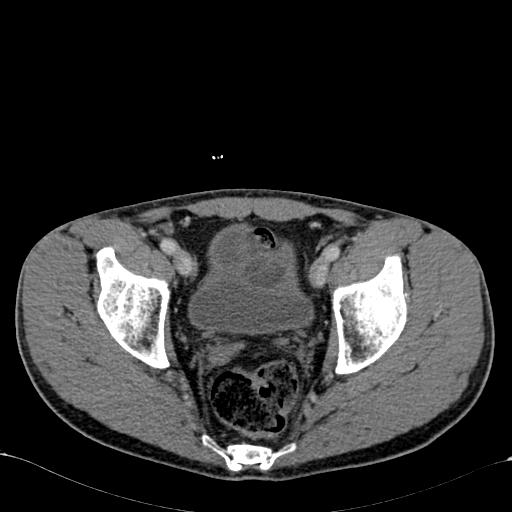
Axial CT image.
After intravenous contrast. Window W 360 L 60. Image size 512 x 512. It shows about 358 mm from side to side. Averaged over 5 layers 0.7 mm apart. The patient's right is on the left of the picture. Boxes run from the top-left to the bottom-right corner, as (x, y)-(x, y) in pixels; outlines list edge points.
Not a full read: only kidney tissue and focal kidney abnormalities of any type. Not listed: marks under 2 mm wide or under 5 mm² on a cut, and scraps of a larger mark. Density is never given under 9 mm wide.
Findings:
No kidney is on this slice, which lies roughly 14 cm below the level of the kidney.